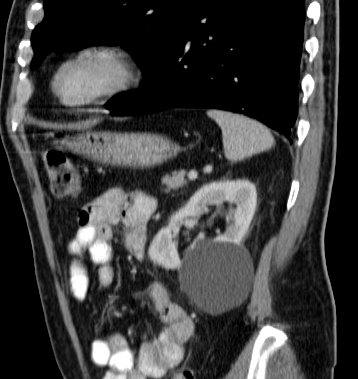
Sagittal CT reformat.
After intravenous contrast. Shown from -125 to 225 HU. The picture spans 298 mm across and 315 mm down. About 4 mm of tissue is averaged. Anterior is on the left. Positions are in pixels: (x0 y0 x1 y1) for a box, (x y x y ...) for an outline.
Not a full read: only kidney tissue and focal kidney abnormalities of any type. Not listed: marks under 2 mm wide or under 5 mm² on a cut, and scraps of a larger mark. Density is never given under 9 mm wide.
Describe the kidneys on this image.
Left kidney tissue: outline (239 178 249 179 256 186 257 190 256 209 251 220 249 229 244 237 244 245 236 245 230 242 213 241 226 231 235 215 236 210 235 205 230 201 216 200 210 204 203 213 194 216 188 216 179 220 176 223 171 239 176 248 178 249 178 252 182 258 182 264 179 273 171 267 165 267 156 264 152 261 149 249 154 238 166 226 171 217 188 202 189 199 201 186 223 180 232 181).
Abnormality of the left kidney, 66 x 64 mm, outline (202 238 211 238 211 240 215 242 231 242 237 245 243 245 248 249 254 260 255 273 254 284 251 294 244 303 217 317 204 314 196 308 184 292 180 289 179 285 179 272 183 257); average density 5 HU, close to water in density, darker than the nearby kidney tissue (about 105 HU).